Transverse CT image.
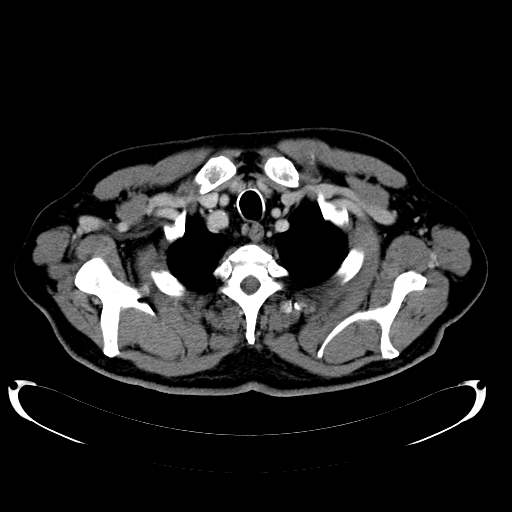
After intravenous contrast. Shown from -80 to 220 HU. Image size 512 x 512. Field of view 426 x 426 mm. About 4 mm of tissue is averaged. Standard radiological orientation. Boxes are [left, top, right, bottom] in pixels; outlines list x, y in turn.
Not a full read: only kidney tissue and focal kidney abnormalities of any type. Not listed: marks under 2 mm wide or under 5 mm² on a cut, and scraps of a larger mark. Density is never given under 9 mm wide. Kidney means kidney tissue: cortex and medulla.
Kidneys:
This slice is about 25 cm above the level of the kidneys and shows no kidney.